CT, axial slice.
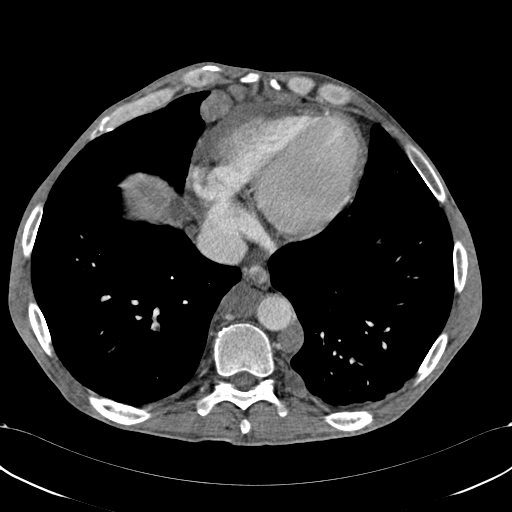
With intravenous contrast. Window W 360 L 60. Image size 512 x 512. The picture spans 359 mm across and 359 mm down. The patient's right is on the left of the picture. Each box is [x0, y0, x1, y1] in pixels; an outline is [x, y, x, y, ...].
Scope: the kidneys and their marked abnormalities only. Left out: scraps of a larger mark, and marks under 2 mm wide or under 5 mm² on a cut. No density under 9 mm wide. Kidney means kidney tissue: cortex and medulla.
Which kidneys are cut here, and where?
The slice lies above the level of the kidney, by roughly 11 cm; no kidney tissue is cut.
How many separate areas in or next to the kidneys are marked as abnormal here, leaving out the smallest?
None.